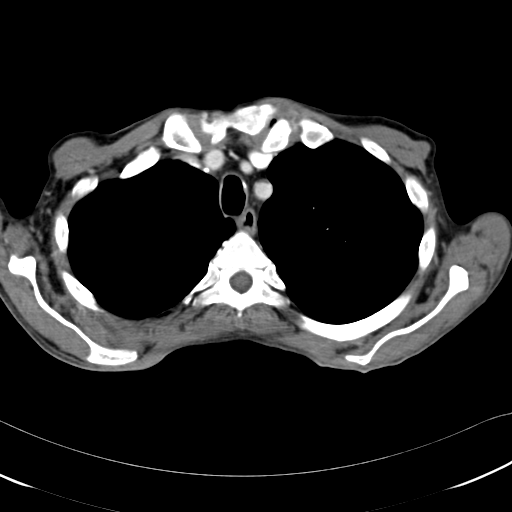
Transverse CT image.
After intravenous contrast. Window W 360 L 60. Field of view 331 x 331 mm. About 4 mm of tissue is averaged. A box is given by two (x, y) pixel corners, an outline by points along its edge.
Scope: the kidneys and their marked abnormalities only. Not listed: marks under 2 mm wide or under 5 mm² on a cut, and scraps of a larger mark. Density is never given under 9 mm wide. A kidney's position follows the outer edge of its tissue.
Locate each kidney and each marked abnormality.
This slice is roughly 19 cm above the level of the kidneys and shows no kidney.